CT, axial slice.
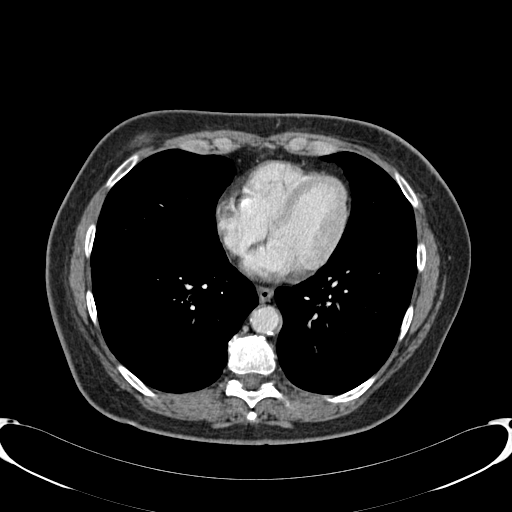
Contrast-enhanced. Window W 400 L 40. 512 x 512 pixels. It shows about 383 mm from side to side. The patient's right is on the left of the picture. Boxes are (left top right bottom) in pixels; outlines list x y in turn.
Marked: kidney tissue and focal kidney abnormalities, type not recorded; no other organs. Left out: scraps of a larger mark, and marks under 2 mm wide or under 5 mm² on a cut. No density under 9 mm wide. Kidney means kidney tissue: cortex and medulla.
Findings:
The slice lies above the level of the kidneys, by roughly 9 cm; no kidney tissue is cut.